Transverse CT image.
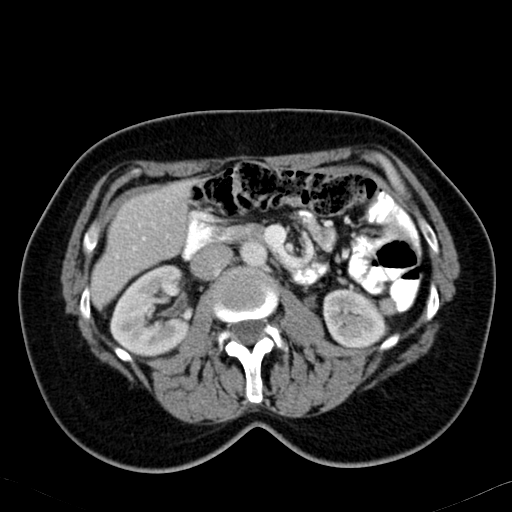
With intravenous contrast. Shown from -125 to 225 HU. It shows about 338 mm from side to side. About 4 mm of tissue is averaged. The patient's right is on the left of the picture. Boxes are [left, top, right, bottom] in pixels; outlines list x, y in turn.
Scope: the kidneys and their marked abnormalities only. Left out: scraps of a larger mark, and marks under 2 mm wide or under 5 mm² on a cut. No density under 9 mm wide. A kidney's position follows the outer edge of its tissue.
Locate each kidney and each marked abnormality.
The right renal parenchyma is at [108, 263, 191, 359]; the slice crosses its mid portion. Left kidney [321, 288, 389, 350], cut through its lower pole.
No focal abnormality is marked in either kidney on this image.